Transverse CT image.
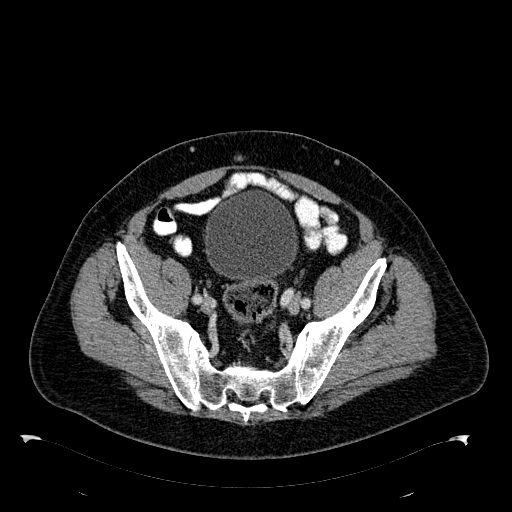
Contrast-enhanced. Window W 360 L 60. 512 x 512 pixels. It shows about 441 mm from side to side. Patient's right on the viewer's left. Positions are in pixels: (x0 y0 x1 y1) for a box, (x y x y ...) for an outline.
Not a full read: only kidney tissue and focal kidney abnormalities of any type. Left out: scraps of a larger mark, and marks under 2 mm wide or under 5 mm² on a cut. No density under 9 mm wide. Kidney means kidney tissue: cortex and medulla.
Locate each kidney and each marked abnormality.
No kidney is on this slice, which lies about 12 cm below the level of the kidneys.